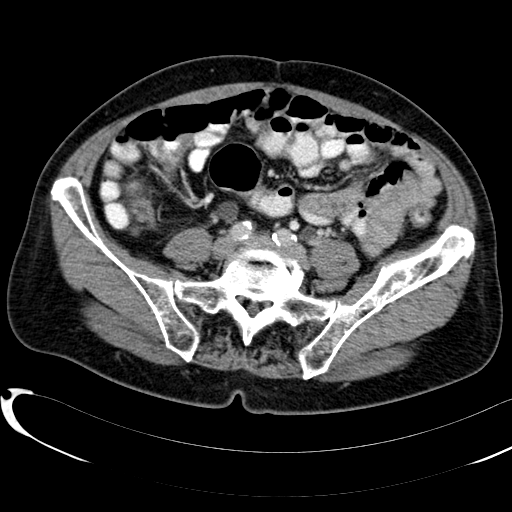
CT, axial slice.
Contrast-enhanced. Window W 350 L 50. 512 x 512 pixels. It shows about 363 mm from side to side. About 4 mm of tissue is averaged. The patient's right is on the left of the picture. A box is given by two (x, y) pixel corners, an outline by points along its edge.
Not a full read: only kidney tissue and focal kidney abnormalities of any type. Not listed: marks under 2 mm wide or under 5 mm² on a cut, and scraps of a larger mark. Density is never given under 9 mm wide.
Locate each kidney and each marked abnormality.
This slice is less than 3 cm below the level of the kidneys and shows no kidney.